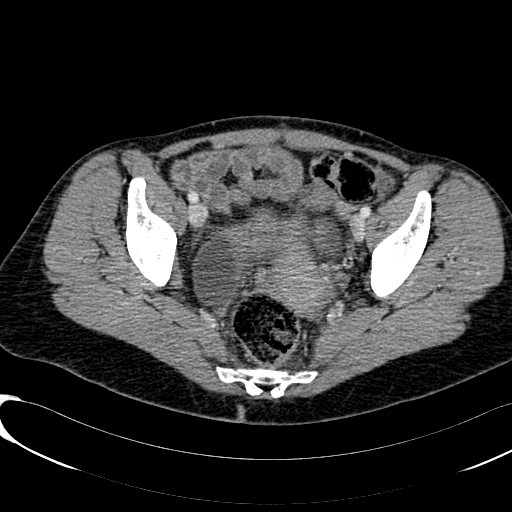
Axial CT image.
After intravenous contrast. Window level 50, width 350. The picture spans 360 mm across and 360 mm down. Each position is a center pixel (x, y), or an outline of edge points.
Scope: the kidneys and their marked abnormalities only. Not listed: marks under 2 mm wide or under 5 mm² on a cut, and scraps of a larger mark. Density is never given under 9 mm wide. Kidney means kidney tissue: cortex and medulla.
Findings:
This slice is roughly 12 cm below the level of the kidneys and shows no kidney.